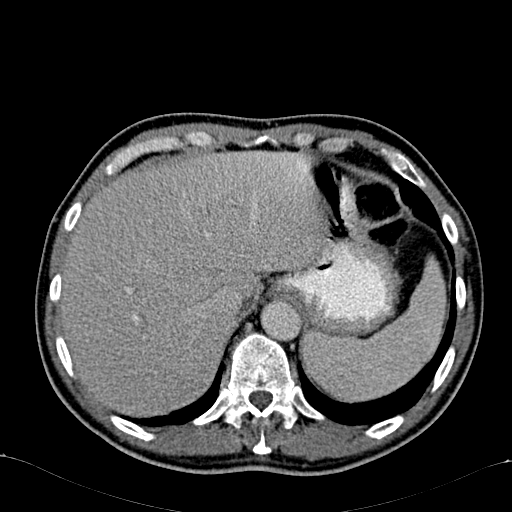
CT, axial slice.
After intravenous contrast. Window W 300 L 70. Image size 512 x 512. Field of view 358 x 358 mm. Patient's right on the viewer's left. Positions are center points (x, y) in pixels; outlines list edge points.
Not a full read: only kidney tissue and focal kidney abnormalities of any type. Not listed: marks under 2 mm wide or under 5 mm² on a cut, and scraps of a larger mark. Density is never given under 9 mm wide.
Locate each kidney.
No kidney is on this slice, which lies roughly 3 cm above the level of the kidney.
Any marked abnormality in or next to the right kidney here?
No.
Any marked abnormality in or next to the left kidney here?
No.